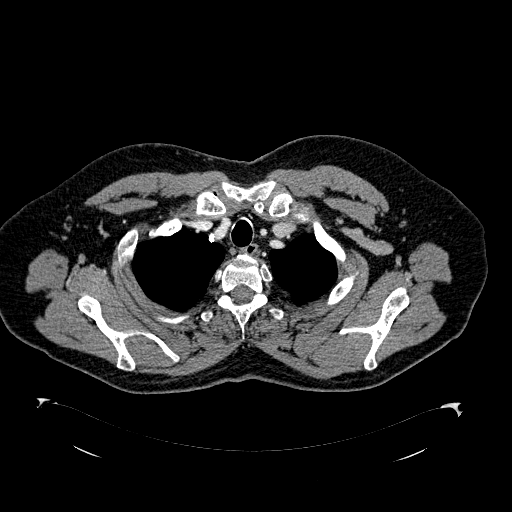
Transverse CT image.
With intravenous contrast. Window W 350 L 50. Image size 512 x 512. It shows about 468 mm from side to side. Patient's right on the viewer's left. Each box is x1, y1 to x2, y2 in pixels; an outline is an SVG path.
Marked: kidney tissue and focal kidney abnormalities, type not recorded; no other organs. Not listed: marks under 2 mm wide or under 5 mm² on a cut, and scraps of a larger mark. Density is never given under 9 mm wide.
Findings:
No kidney is on this slice, which lies about 24 cm above the level of the kidneys.